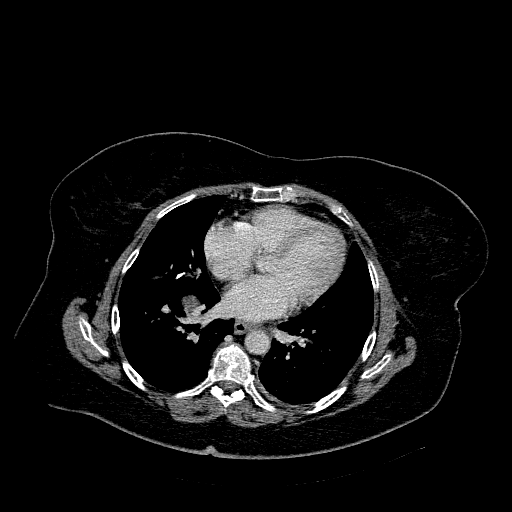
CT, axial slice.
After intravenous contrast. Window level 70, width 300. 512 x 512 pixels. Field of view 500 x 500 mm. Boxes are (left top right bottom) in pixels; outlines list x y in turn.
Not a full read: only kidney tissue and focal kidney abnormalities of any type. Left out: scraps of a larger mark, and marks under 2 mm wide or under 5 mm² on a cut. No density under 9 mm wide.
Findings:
No kidney is on this slice, which lies about 11 cm above the level of the kidneys.